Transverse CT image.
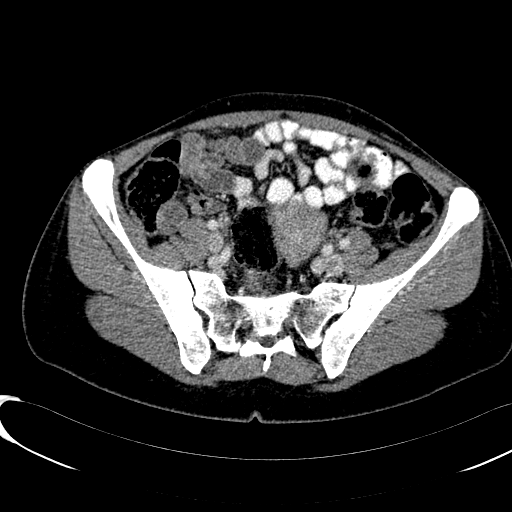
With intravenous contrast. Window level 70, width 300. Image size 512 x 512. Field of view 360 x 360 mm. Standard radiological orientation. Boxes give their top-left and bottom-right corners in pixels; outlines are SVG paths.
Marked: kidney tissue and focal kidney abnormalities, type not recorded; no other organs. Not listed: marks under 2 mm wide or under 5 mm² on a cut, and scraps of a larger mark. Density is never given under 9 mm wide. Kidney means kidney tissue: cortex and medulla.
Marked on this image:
The slice lies below the level of the kidneys, by roughly 7 cm; no kidney tissue is cut.